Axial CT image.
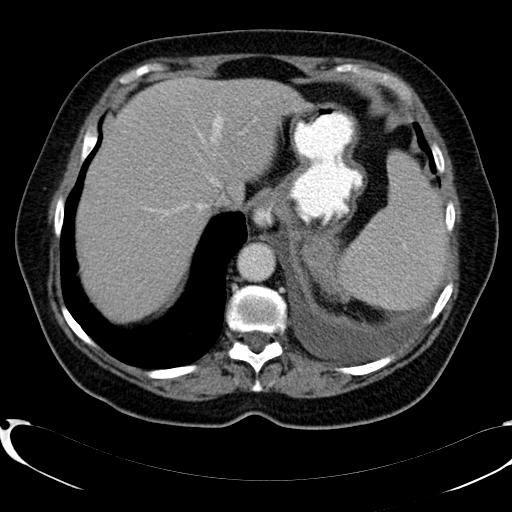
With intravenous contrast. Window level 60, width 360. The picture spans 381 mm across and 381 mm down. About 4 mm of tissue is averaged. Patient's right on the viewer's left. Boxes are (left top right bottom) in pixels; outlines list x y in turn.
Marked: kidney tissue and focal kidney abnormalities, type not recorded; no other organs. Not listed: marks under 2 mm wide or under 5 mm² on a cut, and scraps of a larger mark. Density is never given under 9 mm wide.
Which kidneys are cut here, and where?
The right kidney is not seen on this cut. No left kidney tissue is outlined on this cut, only the mass.
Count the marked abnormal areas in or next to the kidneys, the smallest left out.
One.
- Mass next to the left kidney, 47 x 29 mm, outline (313 236 329 236 336 240 340 247 338 267 336 272 337 283 341 287 341 292 337 295 325 291 322 288 320 282 309 272 304 263 304 244 308 238); more likely arising from the adrenal gland than from the kidney; attenuation near 55 HU.